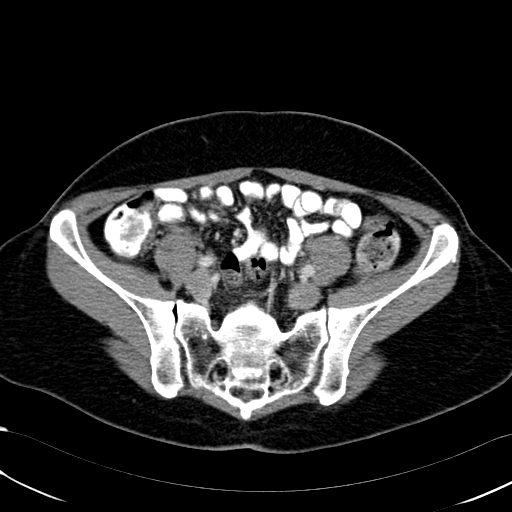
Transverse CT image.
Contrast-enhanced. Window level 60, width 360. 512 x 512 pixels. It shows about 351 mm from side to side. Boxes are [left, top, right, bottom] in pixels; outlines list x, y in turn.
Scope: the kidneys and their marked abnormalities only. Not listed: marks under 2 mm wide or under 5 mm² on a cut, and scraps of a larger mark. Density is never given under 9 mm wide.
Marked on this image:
The slice lies below the level of the kidneys, by about 8 cm; no kidney tissue is cut.